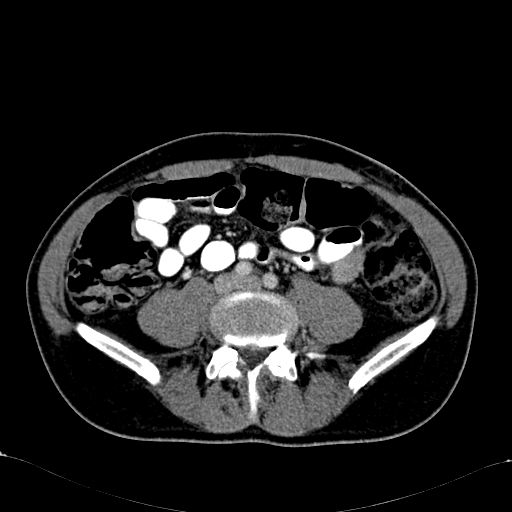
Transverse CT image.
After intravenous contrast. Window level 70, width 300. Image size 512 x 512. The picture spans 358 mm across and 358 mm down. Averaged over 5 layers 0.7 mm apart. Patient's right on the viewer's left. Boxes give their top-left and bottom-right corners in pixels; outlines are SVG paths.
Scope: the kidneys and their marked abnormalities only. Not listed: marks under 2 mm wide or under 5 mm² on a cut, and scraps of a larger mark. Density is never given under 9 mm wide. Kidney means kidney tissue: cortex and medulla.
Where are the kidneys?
This slice is less than 3 cm below the level of the kidney and shows no kidney.
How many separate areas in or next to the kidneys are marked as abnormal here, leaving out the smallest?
None.